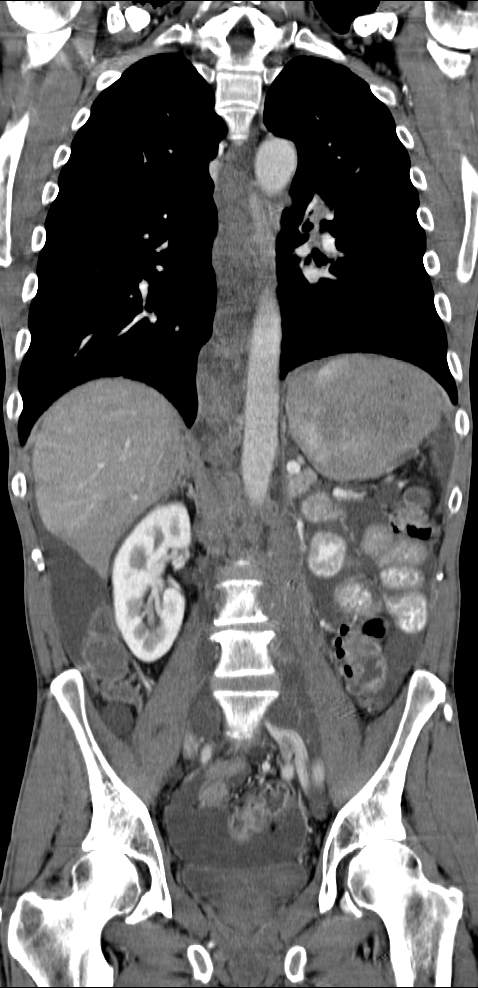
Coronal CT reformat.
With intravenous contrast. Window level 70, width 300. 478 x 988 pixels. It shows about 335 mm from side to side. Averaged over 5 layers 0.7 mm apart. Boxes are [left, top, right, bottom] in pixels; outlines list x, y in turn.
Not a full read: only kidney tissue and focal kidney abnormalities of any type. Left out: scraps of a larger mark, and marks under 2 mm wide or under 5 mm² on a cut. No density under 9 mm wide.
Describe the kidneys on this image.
The right renal parenchyma is at [111, 502, 193, 665]. No left kidney on this image.
The right kidney shows no marked lesion here.